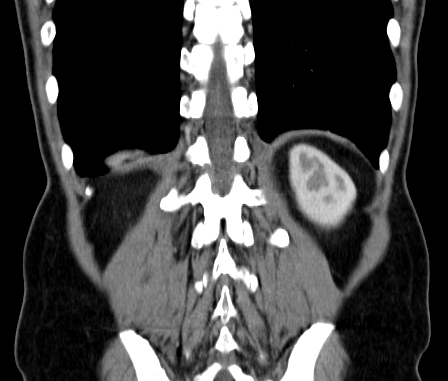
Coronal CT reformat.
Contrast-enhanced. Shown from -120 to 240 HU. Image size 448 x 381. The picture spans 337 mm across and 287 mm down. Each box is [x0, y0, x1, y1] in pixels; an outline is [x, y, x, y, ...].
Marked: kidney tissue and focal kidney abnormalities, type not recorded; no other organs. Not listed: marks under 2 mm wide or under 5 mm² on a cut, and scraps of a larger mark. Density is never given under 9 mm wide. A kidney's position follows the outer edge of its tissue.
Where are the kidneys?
The right kidney is not seen on this cut. Left kidney tissue: [287, 142, 358, 228].
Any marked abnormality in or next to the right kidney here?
No.
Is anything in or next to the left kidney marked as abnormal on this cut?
No. No focal abnormality is marked in the left kidney on this image.